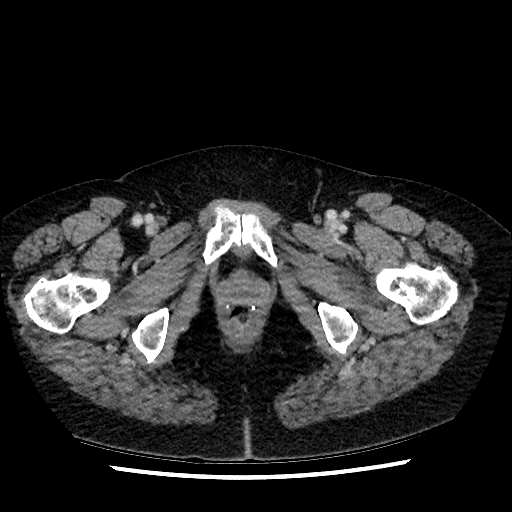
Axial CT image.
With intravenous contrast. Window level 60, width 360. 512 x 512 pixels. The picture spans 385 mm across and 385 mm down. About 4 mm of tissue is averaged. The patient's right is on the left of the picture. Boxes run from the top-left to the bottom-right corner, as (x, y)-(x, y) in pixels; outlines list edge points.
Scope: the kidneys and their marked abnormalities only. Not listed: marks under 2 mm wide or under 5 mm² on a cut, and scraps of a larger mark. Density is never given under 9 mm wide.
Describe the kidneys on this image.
The slice lies below the level of the kidneys, by roughly 21 cm; no kidney tissue is cut.